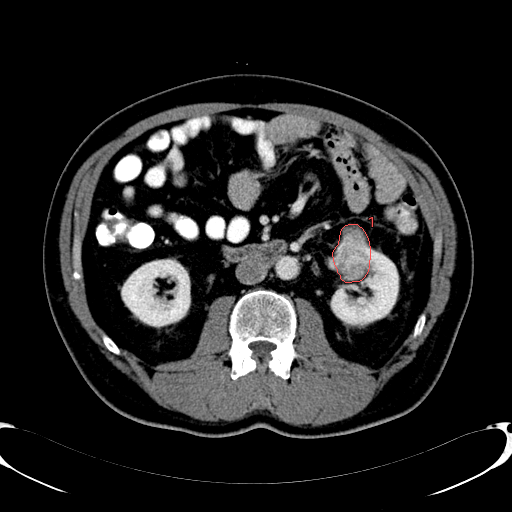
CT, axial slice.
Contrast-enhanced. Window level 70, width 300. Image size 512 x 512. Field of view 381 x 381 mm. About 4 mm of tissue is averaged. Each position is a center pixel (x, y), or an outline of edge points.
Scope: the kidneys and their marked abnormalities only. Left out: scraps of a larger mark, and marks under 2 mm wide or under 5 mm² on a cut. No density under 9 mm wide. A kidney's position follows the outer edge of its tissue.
Right kidney tissue: outline (160, 259) (174, 259) (175, 261) (177, 261) (181, 266) (183, 266) (187, 270) (191, 282) (190, 306) (187, 311) (187, 314) (176, 324) (169, 325) (168, 327) (153, 327) (150, 324) (146, 324) (144, 321) (142, 321) (140, 318) (136, 316) (136, 314) (129, 308) (126, 302) (122, 299) (123, 286) (125, 282) (129, 279) (130, 275) (134, 271) (139, 269) (141, 266) (143, 266) (145, 263). Left kidney tissue: in two parts, center (335, 266) and outline (370, 246) (372, 248) (390, 259) (394, 263) (399, 274) (399, 290) (396, 305) (386, 317) (372, 324) (348, 324) (339, 319) (335, 315) (331, 308) (331, 300) (338, 288) (344, 288) (355, 298) (368, 298) (373, 295) (372, 292) (366, 285) (366, 279) (371, 276) (371, 273) (367, 273).
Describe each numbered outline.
1. Focal abnormality of the left kidney, anterior part, 4.2 x 2.7 cm, attenuation near 105 HU.